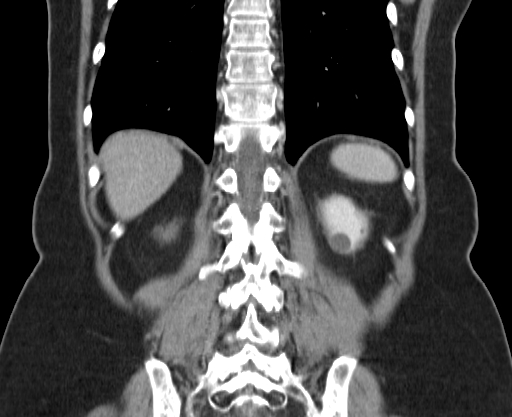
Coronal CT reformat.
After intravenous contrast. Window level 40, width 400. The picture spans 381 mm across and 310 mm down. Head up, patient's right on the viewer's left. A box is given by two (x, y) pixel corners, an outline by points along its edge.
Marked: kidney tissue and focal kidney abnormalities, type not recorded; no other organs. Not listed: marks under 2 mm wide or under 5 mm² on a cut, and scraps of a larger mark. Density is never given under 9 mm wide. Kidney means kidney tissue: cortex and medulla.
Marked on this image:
On the right, this cut meets only the abnormality; it joins the kidney tissue on other slices. Left kidney tissue: outline (330, 196) (343, 196) (349, 199) (366, 217) (368, 221) (367, 235) (356, 253) (353, 255) (345, 255) (345, 252) (347, 252) (350, 249) (351, 245) (351, 242) (345, 234) (341, 232) (335, 234) (327, 233) (326, 226) (328, 224) (324, 219) (323, 204).
10 mm abnormality of the right kidney, at (151, 223)-(164, 236). 20 mm abnormality of the left kidney, medial part, at (326, 231)-(352, 255); about 20 HU inside, lower than the kidney tissue beside it (about 155 HU). Abnormality of the left kidney, at (360, 229)-(365, 234); smaller than 5 mm in this plane.
Summary: three marked abnormalities.